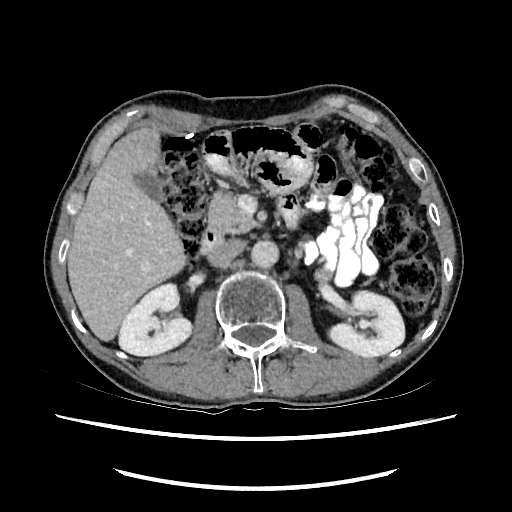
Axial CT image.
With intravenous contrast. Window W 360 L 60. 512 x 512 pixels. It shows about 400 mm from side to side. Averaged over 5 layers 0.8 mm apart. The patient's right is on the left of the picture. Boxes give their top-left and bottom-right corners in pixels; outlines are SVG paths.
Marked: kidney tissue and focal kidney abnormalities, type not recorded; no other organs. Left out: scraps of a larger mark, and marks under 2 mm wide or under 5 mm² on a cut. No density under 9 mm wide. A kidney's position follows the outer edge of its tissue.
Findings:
Right kidney tissue: x1=117 y1=282 x2=194 y2=358, cut through its middle third. Left kidney tissue: x1=327 y1=289 x2=407 y2=358, cut through its middle third.
No abnormality is recorded in either kidney on this cut.